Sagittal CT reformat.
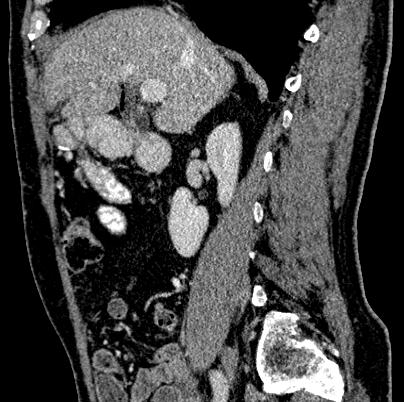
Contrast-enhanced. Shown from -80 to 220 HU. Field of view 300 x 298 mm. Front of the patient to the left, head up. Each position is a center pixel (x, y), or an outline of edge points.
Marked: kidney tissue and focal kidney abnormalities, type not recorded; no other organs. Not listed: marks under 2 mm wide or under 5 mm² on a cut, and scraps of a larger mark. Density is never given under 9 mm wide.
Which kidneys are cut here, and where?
Right kidney tissue: in two parts, outline (180, 188) (186, 188) (191, 191) (191, 196) (196, 200) (201, 207) (205, 209) (208, 215) (207, 231) (200, 242) (196, 255) (190, 258) (180, 255) (174, 249) (168, 231) (170, 205) (172, 202) (173, 195) and outline (228, 123) (234, 123) (235, 126) (240, 128) (242, 131) (242, 143) (240, 151) (239, 168) (236, 177) (236, 186) (233, 192) (234, 198) (231, 200) (231, 203) (228, 206) (223, 207) (219, 203) (219, 200) (217, 198) (216, 191) (218, 187) (218, 183) (214, 173) (208, 164) (205, 148) (206, 141) (210, 134) (220, 124).
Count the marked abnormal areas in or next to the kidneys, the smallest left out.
None.
The right kidney shows no marked lesion here.